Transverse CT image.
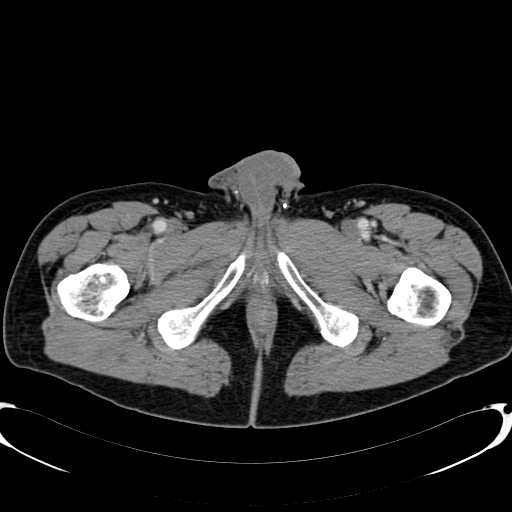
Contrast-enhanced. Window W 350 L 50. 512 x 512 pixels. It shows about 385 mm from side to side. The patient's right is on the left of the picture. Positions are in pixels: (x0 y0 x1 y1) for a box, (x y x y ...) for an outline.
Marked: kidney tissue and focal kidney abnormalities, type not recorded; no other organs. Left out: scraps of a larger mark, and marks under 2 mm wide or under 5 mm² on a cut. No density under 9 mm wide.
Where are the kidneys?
No kidney is on this slice, which lies about 21 cm below the level of the kidneys.
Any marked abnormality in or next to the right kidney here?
No.
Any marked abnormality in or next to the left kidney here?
No.